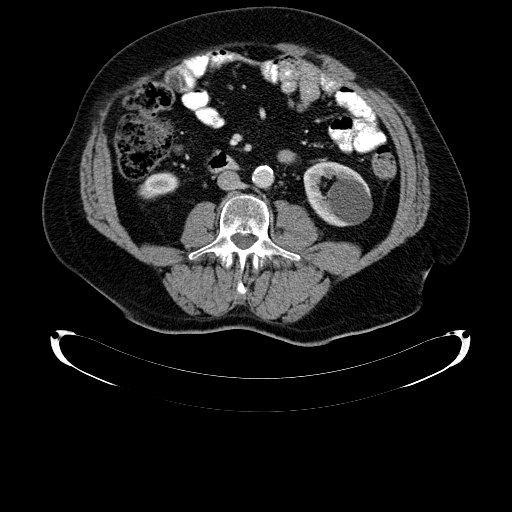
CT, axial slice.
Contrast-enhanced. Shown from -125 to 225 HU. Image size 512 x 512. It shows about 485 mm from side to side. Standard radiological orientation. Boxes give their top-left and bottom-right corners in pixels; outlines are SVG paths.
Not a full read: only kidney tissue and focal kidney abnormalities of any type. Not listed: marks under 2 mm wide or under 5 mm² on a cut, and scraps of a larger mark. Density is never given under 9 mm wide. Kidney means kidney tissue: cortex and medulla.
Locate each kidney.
Right kidney tissue: x1=137 y1=171 x2=181 y2=200, at the level of its lower third. Left kidney tissue: outline M323 162L337 163L354 170L363 178V180L371 190L372 197L366 192L363 185L354 179L338 180L333 176H324L321 178L319 189L323 196L329 194L328 205L331 212L341 220L348 223L347 226H336L327 223L316 213L307 200L304 186V174L312 166Z.
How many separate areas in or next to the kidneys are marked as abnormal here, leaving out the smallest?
One.
The left kidney has an abnormality of 46 x 41 mm, posterolateral part, outline M342 179H355L363 184L366 191L372 199V209L368 218L359 224L350 225L340 220L333 215L329 209V195L326 194L330 190L335 182Z; mean about 10 HU, near water density.